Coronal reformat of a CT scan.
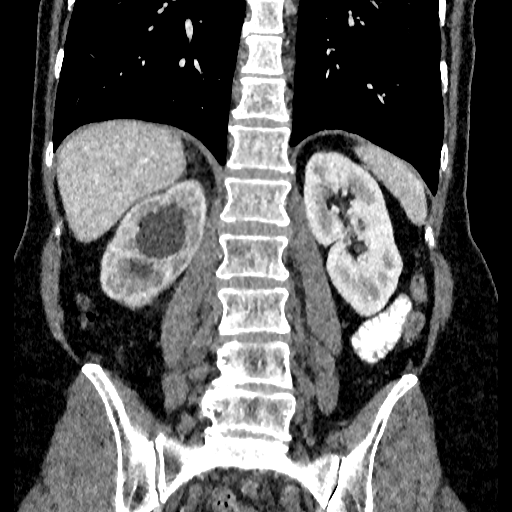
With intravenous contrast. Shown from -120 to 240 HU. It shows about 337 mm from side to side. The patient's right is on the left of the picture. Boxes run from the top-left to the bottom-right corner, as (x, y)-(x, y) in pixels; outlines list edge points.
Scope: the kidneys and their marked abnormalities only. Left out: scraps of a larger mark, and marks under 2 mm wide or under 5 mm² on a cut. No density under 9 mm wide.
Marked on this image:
Right kidney tissue: (98, 179)-(209, 312). Left kidney (302, 150)-(405, 318).
No focal lesion is recorded in either kidney on this cut.